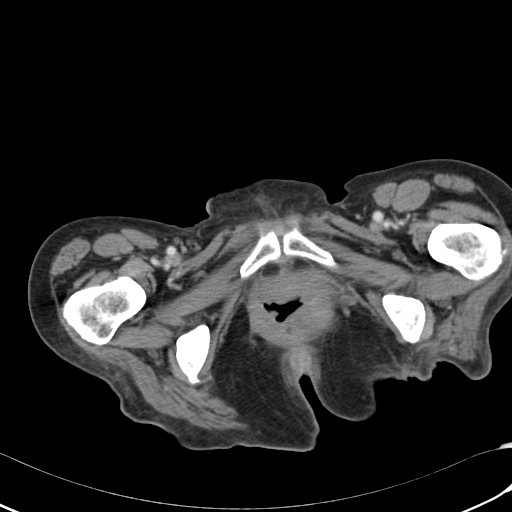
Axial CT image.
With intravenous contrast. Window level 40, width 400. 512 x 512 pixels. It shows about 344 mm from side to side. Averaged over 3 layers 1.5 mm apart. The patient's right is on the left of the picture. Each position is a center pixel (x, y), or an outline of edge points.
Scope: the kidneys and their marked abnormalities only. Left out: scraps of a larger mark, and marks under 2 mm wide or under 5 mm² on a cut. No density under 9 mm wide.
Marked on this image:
The slice lies below the level of the kidneys, by roughly 20 cm; no kidney tissue is cut.